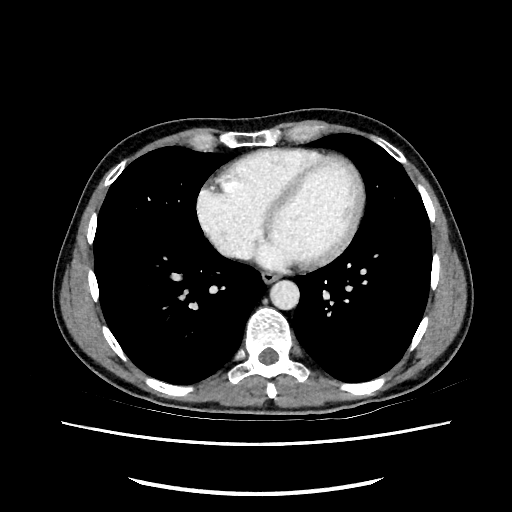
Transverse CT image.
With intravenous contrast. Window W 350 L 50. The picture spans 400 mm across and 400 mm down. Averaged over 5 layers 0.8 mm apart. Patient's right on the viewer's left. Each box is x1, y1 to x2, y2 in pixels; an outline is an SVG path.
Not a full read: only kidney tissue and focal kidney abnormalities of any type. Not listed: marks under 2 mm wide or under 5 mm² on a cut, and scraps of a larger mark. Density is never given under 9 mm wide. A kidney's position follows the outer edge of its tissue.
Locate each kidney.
No kidney is on this slice, which lies roughly 10 cm above the level of the kidneys.
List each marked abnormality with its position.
None.